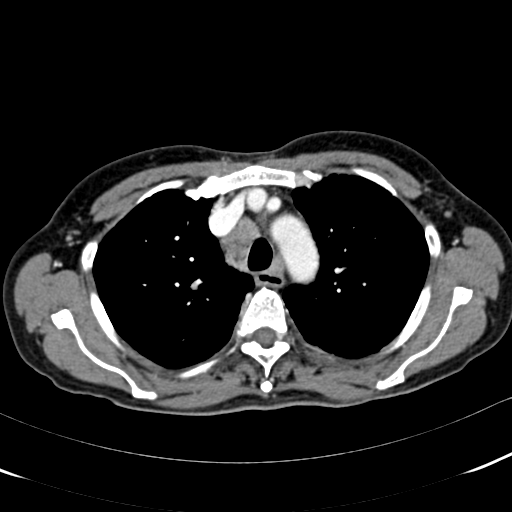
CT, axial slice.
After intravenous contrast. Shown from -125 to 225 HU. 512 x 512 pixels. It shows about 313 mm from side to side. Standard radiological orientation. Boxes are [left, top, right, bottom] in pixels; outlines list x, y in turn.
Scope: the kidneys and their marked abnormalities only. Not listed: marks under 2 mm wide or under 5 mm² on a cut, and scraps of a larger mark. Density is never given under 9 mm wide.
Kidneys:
This slice is about 17 cm above the level of the kidneys and shows no kidney.